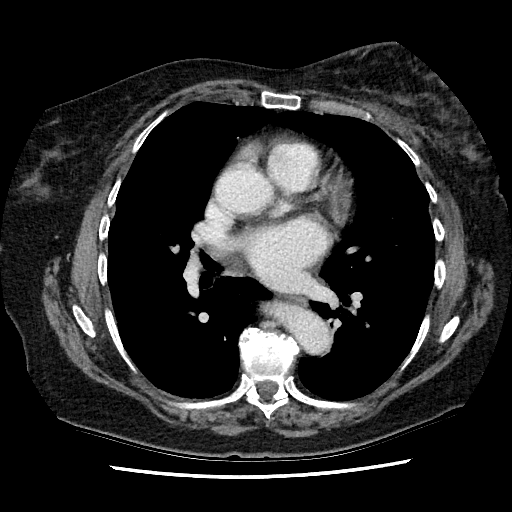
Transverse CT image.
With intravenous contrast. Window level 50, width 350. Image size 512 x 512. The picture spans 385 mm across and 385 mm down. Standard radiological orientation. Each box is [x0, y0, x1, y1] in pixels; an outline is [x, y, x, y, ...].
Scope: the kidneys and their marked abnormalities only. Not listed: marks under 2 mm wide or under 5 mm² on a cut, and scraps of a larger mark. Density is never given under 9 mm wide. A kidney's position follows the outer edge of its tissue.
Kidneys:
No kidney is on this slice, which lies roughly 7 cm above the level of the kidneys.